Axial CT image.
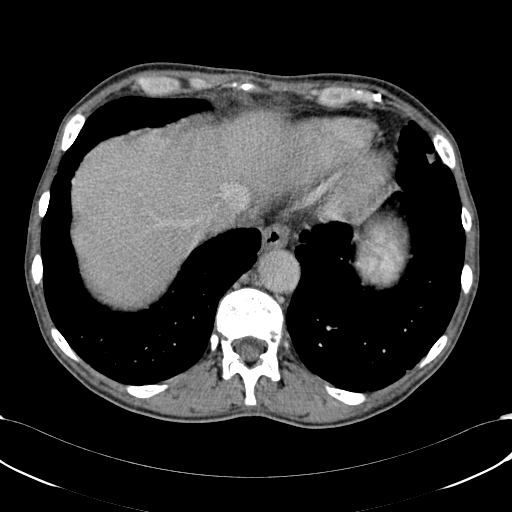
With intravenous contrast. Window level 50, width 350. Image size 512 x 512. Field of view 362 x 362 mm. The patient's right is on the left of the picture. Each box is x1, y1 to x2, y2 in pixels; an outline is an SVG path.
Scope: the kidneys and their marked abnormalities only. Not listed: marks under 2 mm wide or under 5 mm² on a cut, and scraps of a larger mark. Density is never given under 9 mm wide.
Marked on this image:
No kidney is on this slice, which lies roughly 3 cm above the level of the kidneys.